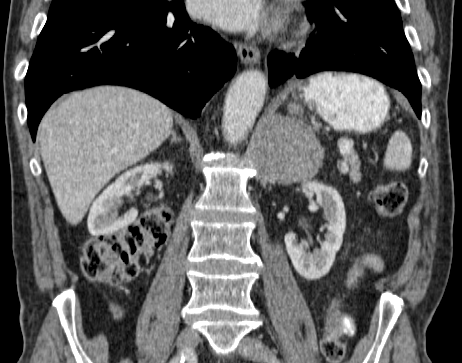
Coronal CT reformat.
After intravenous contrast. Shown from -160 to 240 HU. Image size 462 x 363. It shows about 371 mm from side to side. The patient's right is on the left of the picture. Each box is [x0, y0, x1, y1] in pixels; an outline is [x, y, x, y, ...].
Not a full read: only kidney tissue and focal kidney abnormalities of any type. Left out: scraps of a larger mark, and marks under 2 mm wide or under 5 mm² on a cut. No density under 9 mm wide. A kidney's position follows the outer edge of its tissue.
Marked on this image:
Right kidney tissue: [85, 161, 172, 237]. Left kidney tissue: [282, 179, 348, 282].
No focal abnormality is marked in either kidney on this image.